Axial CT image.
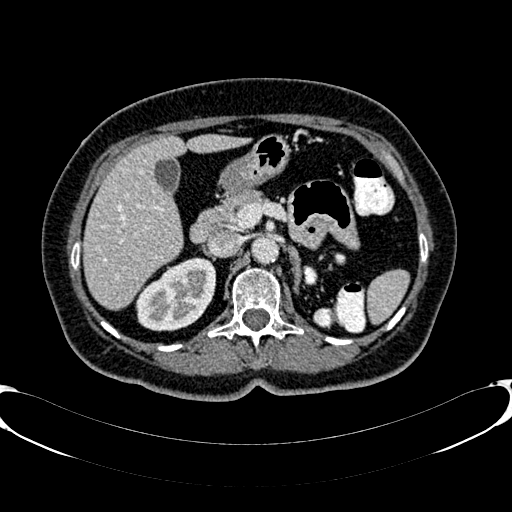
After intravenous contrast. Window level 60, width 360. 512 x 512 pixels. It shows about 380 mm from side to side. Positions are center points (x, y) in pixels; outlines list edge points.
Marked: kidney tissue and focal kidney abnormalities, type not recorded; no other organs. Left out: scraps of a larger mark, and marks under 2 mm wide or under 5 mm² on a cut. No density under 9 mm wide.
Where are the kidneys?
Right kidney tissue: outline (192, 258) (207, 259) (214, 265) (216, 270) (215, 293) (206, 312) (195, 322) (174, 331) (153, 332) (145, 329) (141, 325) (136, 316) (136, 301) (141, 291) (146, 285) (157, 280) (163, 273) (171, 267), at the level of its upper pole. No left kidney on this image.
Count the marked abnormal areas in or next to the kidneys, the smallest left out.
None.
No focal abnormality is marked in the right kidney on this image.